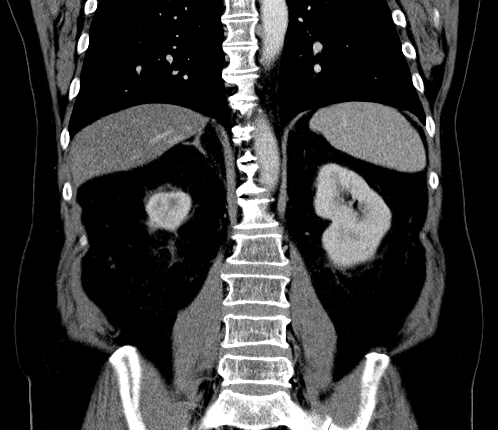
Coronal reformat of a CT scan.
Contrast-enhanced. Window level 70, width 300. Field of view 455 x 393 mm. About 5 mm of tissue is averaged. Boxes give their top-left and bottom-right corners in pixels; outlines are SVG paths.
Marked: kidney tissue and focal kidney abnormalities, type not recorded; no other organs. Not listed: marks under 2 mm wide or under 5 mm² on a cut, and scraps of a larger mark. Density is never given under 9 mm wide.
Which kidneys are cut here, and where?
Right kidney tissue: x1=144 y1=188 x2=194 y2=232. Left kidney x1=313 y1=161 x2=394 y2=271.
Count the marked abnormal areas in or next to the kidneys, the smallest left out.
None.
No focal abnormality is recorded in either kidney on this cut.